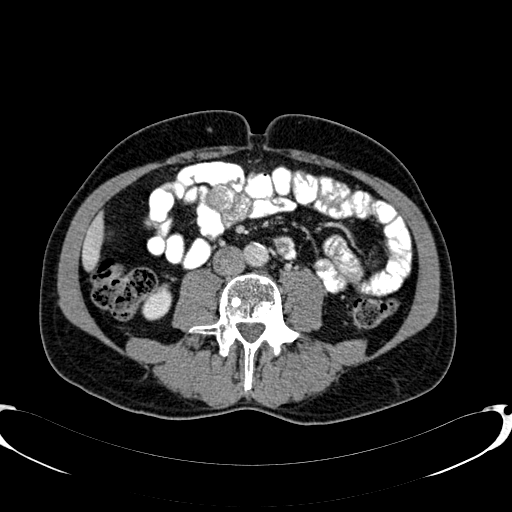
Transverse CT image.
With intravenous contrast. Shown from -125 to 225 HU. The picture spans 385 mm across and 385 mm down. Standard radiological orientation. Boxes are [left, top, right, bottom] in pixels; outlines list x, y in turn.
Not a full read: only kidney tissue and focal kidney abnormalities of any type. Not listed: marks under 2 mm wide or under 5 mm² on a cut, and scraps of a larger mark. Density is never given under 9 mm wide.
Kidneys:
Right kidney [142, 285, 173, 321]; the slice crosses its lower third. The left kidney is not seen on this cut.
No focal lesion is recorded in the right kidney on this cut.